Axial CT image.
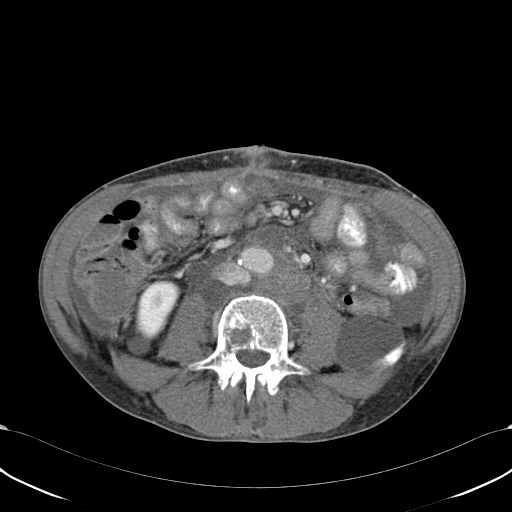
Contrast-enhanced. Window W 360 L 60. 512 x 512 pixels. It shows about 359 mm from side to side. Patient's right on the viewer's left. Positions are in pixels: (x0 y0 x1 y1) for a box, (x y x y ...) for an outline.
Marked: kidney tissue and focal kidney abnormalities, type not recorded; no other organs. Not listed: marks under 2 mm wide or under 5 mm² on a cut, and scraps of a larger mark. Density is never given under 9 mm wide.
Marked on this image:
The right renal parenchyma is at (138 279 182 340), cut through its lower pole. No left kidney on this image.
No focal abnormality is marked in the right kidney on this image.